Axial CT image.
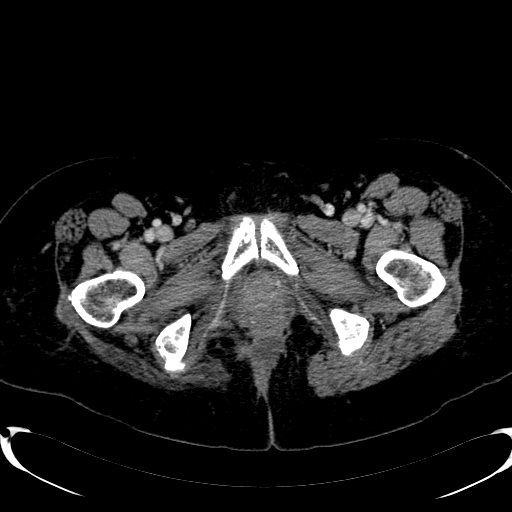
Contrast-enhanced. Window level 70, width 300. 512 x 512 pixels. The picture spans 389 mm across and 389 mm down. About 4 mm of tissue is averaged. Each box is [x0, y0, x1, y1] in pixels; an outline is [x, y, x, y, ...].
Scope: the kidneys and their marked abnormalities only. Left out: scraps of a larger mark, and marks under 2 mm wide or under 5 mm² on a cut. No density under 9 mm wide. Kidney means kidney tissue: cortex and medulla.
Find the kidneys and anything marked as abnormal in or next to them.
This slice is roughly 21 cm below the level of the kidneys and shows no kidney.